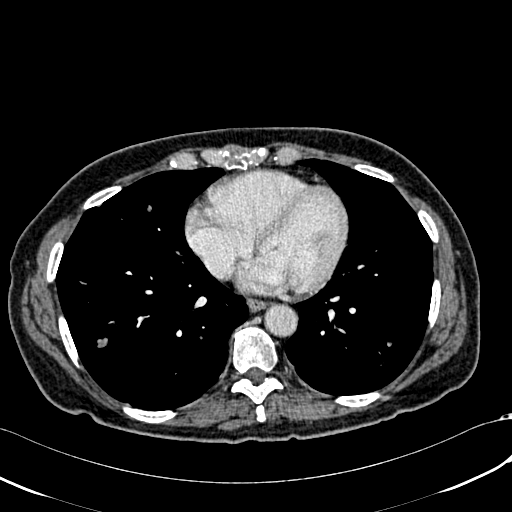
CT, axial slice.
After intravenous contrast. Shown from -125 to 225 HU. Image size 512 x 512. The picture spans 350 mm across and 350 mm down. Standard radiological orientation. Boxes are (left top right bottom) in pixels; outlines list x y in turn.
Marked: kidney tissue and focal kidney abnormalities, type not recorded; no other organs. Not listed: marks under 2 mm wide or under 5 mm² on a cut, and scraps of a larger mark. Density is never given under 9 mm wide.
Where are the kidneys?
No kidney is on this slice, which lies roughly 9 cm above the level of the kidneys.
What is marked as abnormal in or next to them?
None.